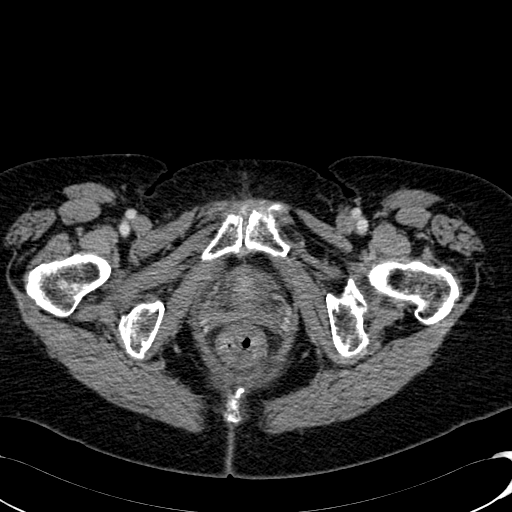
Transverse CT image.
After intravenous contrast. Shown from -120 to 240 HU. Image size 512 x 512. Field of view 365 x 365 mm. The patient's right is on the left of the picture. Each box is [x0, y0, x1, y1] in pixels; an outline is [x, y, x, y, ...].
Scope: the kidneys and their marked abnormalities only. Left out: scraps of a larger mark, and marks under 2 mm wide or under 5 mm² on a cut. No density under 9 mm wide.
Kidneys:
The slice lies below the level of the kidneys, by about 16 cm; no kidney tissue is cut.